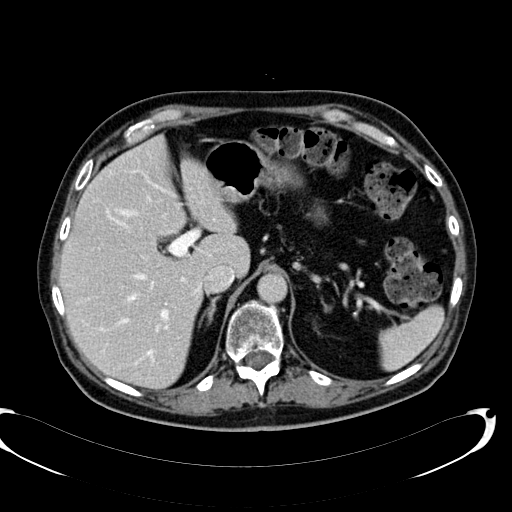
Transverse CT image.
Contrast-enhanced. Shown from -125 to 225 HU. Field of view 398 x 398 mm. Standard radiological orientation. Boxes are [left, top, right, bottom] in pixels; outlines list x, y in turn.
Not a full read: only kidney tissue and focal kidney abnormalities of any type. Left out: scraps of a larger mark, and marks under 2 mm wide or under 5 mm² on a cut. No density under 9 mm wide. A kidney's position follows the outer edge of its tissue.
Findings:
No kidney is on this slice, which lies less than 3 cm above the level of the kidneys.